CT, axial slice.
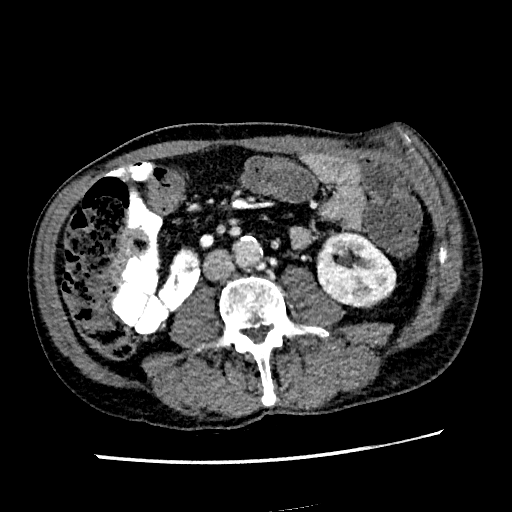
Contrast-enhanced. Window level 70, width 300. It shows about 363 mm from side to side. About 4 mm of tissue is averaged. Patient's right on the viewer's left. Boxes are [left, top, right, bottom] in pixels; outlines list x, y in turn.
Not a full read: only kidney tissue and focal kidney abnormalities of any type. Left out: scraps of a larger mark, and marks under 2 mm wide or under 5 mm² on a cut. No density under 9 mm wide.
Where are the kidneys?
No right kidney on this image. The left renal parenchyma is at [315, 232, 398, 309].
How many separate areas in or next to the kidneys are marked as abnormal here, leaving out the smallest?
None.
No focal abnormality is marked in the left kidney on this image.